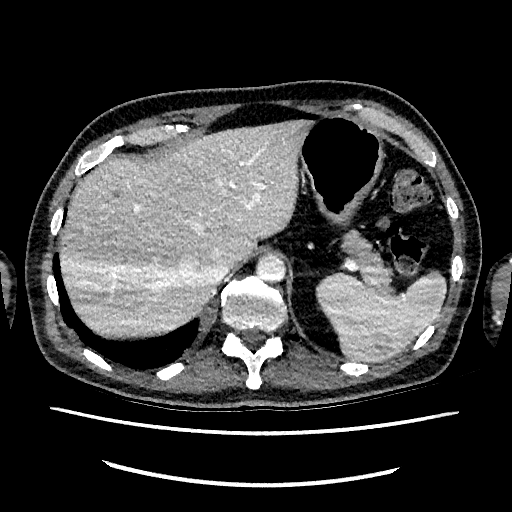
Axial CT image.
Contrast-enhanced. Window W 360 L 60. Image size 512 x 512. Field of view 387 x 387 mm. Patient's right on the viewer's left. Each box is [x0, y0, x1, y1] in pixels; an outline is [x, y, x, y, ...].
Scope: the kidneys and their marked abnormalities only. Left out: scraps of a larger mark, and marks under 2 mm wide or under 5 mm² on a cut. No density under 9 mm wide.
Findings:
This slice is less than 3 cm above the level of the kidney and shows no kidney.